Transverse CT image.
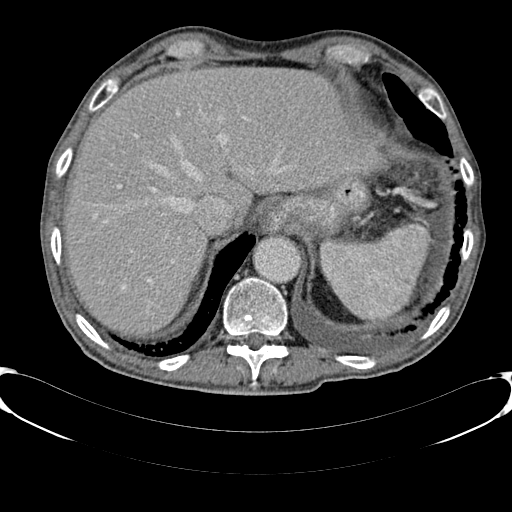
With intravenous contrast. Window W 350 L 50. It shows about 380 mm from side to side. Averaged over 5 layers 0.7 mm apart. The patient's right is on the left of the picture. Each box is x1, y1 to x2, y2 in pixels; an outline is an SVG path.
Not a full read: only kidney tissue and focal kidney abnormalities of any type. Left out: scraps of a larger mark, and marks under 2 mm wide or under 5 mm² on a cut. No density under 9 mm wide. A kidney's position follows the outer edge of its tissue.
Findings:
No kidney is on this slice, which lies less than 3 cm above the level of the kidneys.